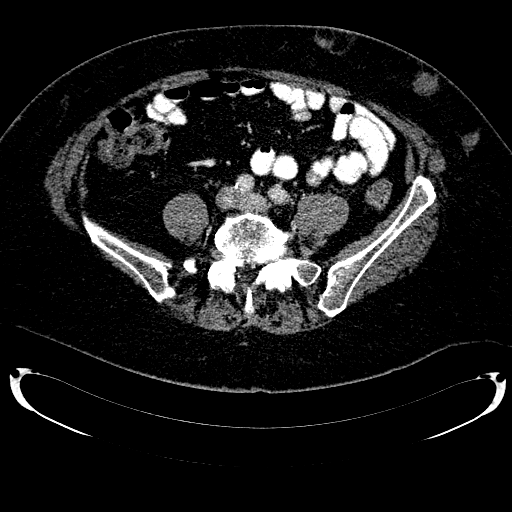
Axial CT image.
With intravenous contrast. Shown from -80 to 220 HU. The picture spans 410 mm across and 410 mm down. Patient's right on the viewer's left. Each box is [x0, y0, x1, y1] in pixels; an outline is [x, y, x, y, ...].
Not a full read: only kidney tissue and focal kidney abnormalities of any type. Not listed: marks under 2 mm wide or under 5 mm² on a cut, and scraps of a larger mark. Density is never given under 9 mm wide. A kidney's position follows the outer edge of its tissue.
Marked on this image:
The slice lies below the level of the kidney, by less than 3 cm; no kidney tissue is cut.